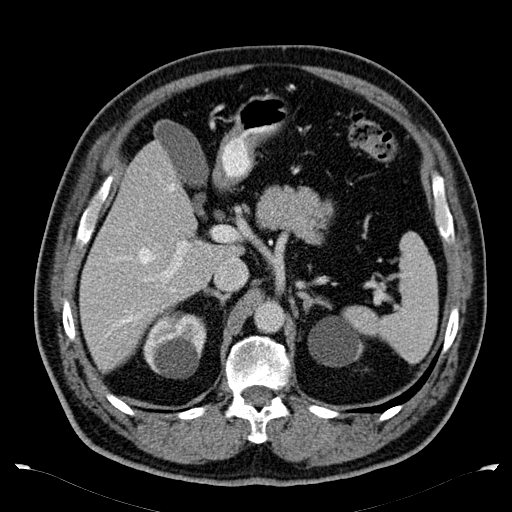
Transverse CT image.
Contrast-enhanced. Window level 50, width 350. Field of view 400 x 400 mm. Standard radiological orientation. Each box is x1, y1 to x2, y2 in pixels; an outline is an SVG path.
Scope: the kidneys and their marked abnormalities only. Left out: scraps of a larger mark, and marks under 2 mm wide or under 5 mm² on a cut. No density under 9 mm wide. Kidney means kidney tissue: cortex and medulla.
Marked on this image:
Right kidney tissue: outline M183 314L198 317L200 318L203 324L205 330V340L201 353H197L196 347L193 343L185 338L179 336L163 344L155 352L153 356V363L156 369L154 370L145 358L144 345L150 329L163 317Z; the slice crosses its upper pole. On the left, this cut meets only the lesion; it joins the kidney tissue on other slices.
[{"finding": "lesion", "kidney": "right", "site": "posterior part", "size": "36 by 33 mm", "density": "attenuation near 5 HU, close to water in density, lower than the kidney tissue beside it (about 110 HU)", "location": "outline M178 336L186 338L194 343L198 353L199 366L196 372L187 379H177L163 376L158 373L153 364V355L158 347Z"},
{"finding": "lesion", "kidney": "left", "size": "42 by 38 mm", "density": "average density 0 HU, close to water in density", "location": "outline M334 316L344 318L349 323L359 339V350L355 361L351 364L341 367H326L320 364L312 357L308 347L309 332L314 325L323 318Z"}]